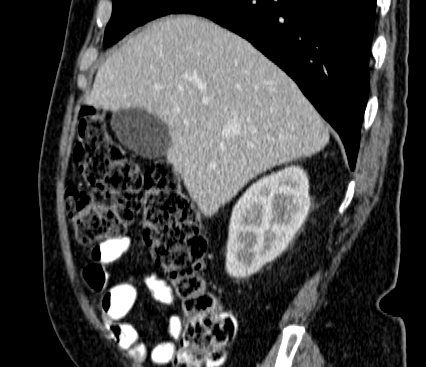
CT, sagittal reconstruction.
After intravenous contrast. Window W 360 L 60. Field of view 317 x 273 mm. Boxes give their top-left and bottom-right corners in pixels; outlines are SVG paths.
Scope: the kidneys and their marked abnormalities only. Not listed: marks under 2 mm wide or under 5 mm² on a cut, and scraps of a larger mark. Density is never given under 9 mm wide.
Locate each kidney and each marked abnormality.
The right renal parenchyma is at x1=224 y1=165 x2=314 y2=282.
The right kidney shows no marked focal lesion here.